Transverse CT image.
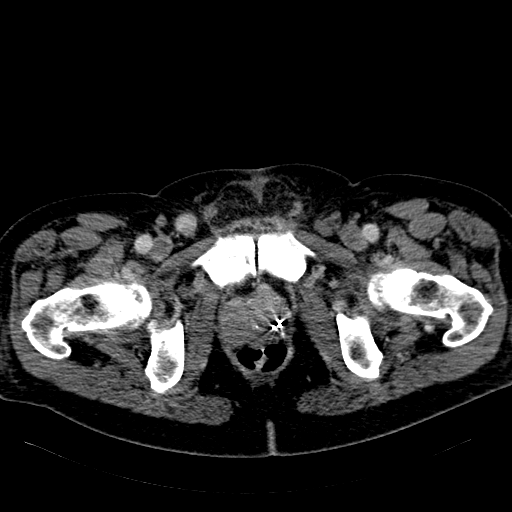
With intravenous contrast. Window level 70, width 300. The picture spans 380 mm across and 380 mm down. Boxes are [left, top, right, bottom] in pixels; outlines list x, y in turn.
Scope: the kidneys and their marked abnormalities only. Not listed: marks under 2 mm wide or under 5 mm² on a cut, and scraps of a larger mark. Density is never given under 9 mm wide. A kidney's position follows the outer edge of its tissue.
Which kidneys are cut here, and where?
No kidney is on this slice, which lies about 19 cm below the level of the kidneys.
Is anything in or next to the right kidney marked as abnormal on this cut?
No.
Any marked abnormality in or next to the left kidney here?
No.